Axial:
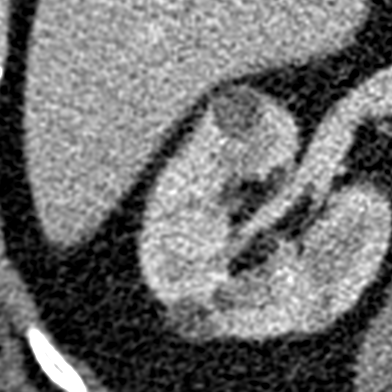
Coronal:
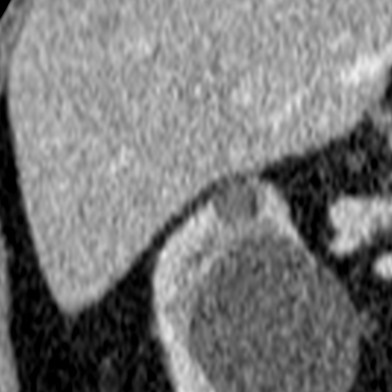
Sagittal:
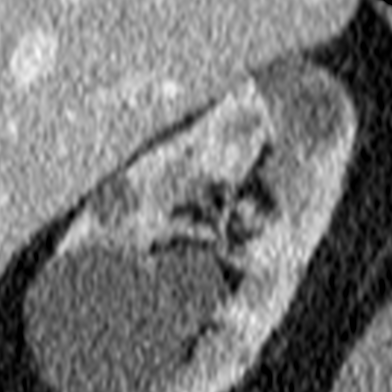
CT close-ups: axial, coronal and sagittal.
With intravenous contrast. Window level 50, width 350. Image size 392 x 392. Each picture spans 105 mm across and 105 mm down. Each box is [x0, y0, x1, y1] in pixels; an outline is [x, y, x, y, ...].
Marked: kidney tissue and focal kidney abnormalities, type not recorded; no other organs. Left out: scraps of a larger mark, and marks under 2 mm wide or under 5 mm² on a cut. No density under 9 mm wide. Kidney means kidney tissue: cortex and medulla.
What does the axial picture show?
Right kidney tissue: outline [266, 98, 285, 106, 297, 130, 297, 143, 291, 161, 276, 176, 255, 176, 241, 182, 233, 190, 230, 196, 230, 233, 224, 248, 227, 265, 234, 272, 238, 273, 251, 267, 263, 267, 278, 255, 301, 249, 321, 226, 327, 212, 336, 200, 345, 191, 354, 188, 370, 188, 388, 206, 388, 215, 391, 218, 391, 239, 388, 248, 382, 255, 376, 275, 368, 283, 362, 295, 344, 313, 328, 320, 323, 325, 308, 331, 286, 331, 282, 334, 231, 334, 229, 332, 218, 334, 218, 321, 212, 312, 216, 310, 226, 313, 236, 305, 236, 299, 232, 291, 223, 282, 220, 282, 213, 289, 211, 300, 206, 300, 201, 293, 191, 293, 188, 296, 179, 296, 173, 299, 168, 305, 163, 304, 151, 287, 145, 275, 145, 266, 142, 263, 142, 236, 145, 232, 148, 197, 166, 162, 175, 156, 184, 158, 189, 153, 187, 138, 205, 111, 209, 112, 210, 122, 226, 138, 247, 144, 265, 112].
| Finding | Site and notes | Size | Density | Location |
|---|---|---|---|---|
| focal abnormality, right kidney | posterolateral part | 15 x 14 mm | attenuation near 10 HU, darker than the nearby kidney tissue (about 115 HU) | [161, 291, 220, 345] |
| focal abnormality, right kidney | only its edge is cut here | - | - | [175, 139, 191, 160] |
| focal abnormality, right kidney | anterior part | 17 x 16 mm | average density 20 HU, lower than the kidney tissue beside it (about 100 HU) | [207, 83, 267, 146] |
| focal abnormality, right kidney | - | 8 x 7 mm | - | [210, 280, 238, 315] |
| focal abnormality, right kidney | seen only at its margin on this cut | - | - | [319, 292, 334, 310] |
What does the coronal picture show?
Right kidney tissue: outline [266, 192, 279, 195, 287, 203, 290, 208, 287, 214, 288, 218, 299, 233, 302, 244, 295, 244, 282, 234, 246, 235, 197, 281, 189, 305, 189, 351, 187, 355, 208, 372, 217, 391, 181, 391, 175, 374, 166, 358, 154, 313, 155, 271, 160, 255, 175, 231, 204, 205, 208, 204, 212, 207, 219, 221, 226, 227, 235, 228, 243, 223, 257, 220, 262, 214] (cut off by the picture's edge).
| Finding | Site and notes | Size | Density | Location |
|---|---|---|---|---|
| focal abnormality, right kidney | seen only at its margin on this cut | - | - | [165, 298, 180, 318] |
| focal abnormality, right kidney | cut off by the picture's edge | - | - | outline [247, 234, 284, 234, 296, 244, 304, 246, 352, 302, 356, 319, 356, 332, 359, 338, 359, 362, 349, 391, 217, 391, 207, 372, 187, 356, 189, 349, 189, 303, 195, 283, 213, 263, 230, 251, 236, 242] |
| focal abnormality, right kidney | - | 15 x 14 mm | - | [208, 172, 268, 231] |
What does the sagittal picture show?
Right kidney tissue: outline [247, 80, 252, 81, 263, 98, 284, 113, 283, 129, 302, 136, 299, 147, 303, 153, 317, 154, 330, 149, 352, 116, 357, 120, 359, 131, 351, 152, 347, 175, 334, 204, 328, 232, 316, 256, 307, 266, 300, 267, 296, 271, 299, 289, 293, 300, 293, 305, 253, 366, 234, 386, 225, 391, 156, 391, 168, 384, 182, 371, 180, 365, 182, 356, 179, 352, 179, 343, 188, 326, 193, 326, 207, 335, 213, 334, 219, 329, 220, 298, 227, 295, 232, 289, 240, 271, 244, 252, 264, 219, 269, 215, 275, 198, 268, 175, 262, 172, 249, 173, 236, 184, 210, 191, 189, 200, 172, 214, 170, 234, 146, 262, 139, 261, 133, 253, 117, 248, 106, 240, 88, 241, 72, 247, 64, 256, 56, 254, 68, 230, 85, 211, 104, 228, 122, 222, 127, 214, 141, 202, 140, 192, 129, 181, 129, 174, 135, 163, 150, 154, 167, 139, 197, 121, 215, 101, 233, 92].
| Finding | Site and notes | Size | Density | Location |
|---|---|---|---|---|
| focal abnormality, right kidney | cut off by the picture's edge | - | - | outline [91, 240, 108, 240, 117, 247, 133, 252, 143, 262, 146, 261, 153, 251, 203, 251, 217, 265, 220, 282, 214, 305, 202, 317, 195, 320, 180, 339, 178, 355, 182, 373, 168, 385, 155, 391, 58, 391, 31, 353, 26, 333, 25, 303, 34, 286, 41, 265, 64, 255, 70, 247] |
| focal abnormality, right kidney | anterior interpolar region | 16 x 14 mm | - | [84, 170, 143, 230] |
| focal abnormality, right kidney | posterior upper pole | 31 x 21 mm | - | [246, 58, 353, 156] |
| focal abnormality, right kidney | under 5 mm on this cut | - | - | [293, 263, 309, 281] |
Axial [207, 83, 267, 146], coronal [208, 172, 268, 231] and sagittal [84, 170, 143, 230] show the same focal abnormality: right kidney, anterior interpolar region, 15 mm wide, 16 mm deep and 15 mm tall on these cuts.